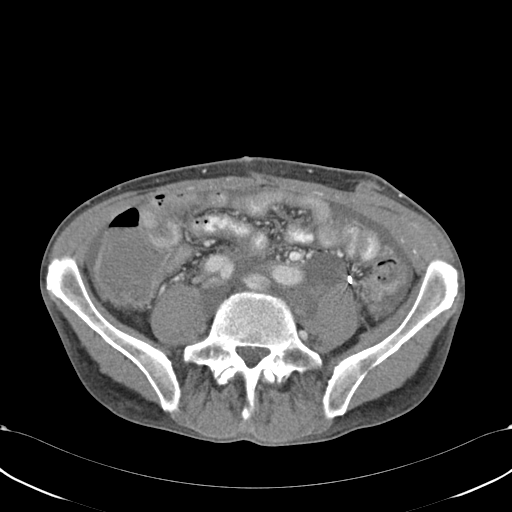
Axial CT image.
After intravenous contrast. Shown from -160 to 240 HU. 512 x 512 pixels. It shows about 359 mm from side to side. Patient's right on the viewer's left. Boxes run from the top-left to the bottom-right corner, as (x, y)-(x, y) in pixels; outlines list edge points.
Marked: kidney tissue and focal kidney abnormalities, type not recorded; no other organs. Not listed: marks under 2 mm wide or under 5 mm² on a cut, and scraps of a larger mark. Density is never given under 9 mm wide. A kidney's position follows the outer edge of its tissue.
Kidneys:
This slice is about 3 cm below the level of the kidney and shows no kidney.